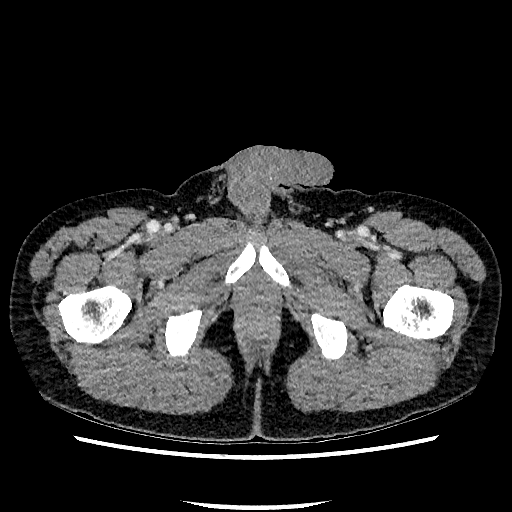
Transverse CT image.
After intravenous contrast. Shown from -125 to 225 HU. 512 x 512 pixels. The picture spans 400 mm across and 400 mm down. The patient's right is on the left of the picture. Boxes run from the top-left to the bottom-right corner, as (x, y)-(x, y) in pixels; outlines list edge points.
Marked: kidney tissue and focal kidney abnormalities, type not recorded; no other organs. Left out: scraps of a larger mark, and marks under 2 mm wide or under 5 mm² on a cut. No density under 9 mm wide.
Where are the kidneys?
No kidney is on this slice, which lies about 24 cm below the level of the kidneys.
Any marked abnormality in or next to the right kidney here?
No.
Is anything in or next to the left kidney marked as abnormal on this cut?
No.